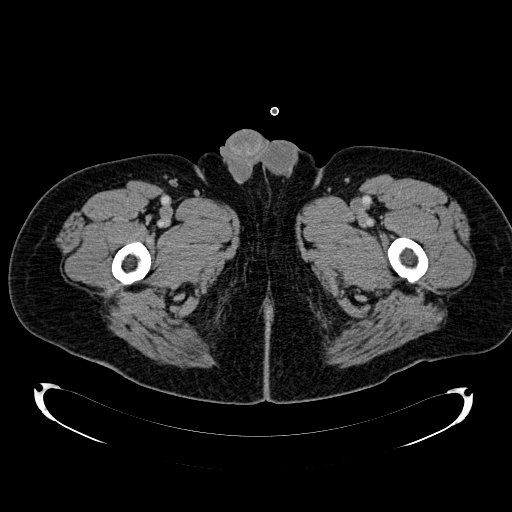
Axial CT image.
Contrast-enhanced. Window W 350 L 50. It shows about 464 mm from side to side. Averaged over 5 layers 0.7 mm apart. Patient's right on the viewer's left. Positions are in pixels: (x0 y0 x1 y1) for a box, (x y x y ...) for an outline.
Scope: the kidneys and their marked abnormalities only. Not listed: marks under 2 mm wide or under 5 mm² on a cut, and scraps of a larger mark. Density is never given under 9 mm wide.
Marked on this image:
The slice lies below the level of the kidneys, by roughly 28 cm; no kidney tissue is cut.